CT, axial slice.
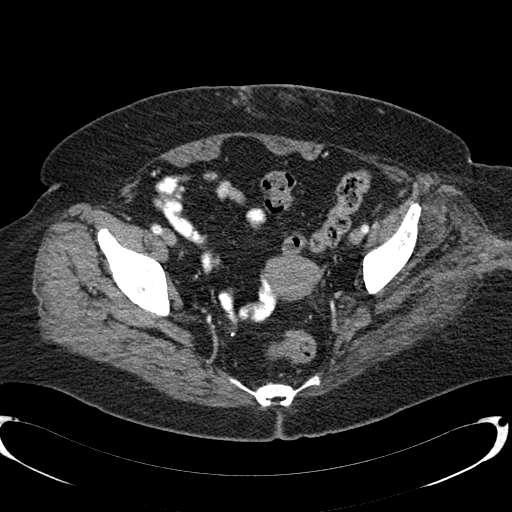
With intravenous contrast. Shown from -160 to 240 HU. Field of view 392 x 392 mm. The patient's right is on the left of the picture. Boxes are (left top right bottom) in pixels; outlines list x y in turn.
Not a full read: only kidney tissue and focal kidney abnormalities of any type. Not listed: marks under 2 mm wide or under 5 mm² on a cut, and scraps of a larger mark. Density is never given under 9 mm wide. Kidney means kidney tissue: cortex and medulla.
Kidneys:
The slice lies below the level of the kidneys, by about 15 cm; no kidney tissue is cut.